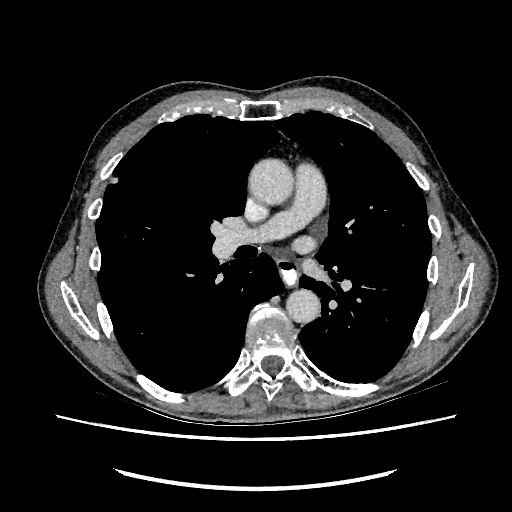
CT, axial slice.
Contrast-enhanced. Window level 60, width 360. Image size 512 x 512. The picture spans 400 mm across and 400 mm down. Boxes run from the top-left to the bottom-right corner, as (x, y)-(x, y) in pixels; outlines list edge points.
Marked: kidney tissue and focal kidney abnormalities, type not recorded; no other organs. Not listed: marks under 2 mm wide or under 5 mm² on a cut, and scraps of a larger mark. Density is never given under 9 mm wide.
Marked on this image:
No kidney is on this slice, which lies roughly 13 cm above the level of the kidneys.